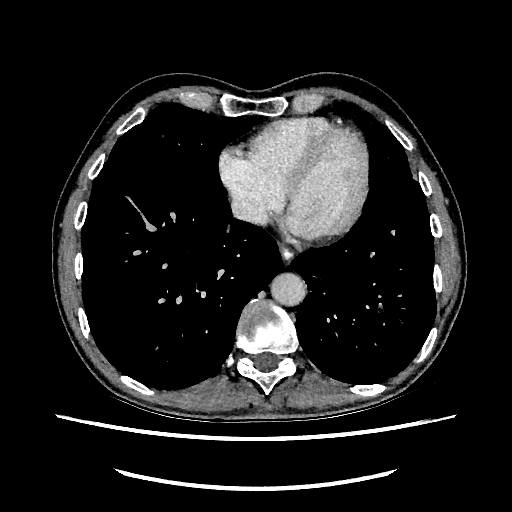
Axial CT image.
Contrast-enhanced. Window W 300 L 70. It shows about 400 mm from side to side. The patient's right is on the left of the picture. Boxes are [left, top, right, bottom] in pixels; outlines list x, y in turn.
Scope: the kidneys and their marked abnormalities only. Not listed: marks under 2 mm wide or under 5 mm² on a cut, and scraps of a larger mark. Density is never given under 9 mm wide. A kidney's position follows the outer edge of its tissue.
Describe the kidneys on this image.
The slice lies above the level of the kidneys, by about 6 cm; no kidney tissue is cut.